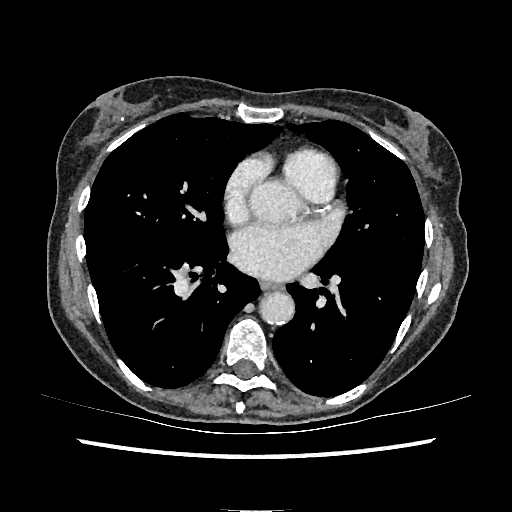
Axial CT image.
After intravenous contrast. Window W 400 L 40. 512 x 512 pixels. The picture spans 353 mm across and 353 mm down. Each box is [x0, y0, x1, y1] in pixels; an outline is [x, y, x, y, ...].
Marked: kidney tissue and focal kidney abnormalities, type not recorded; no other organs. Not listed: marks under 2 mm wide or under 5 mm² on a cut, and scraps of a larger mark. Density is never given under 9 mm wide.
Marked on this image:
No kidney is on this slice, which lies roughly 11 cm above the level of the kidneys.